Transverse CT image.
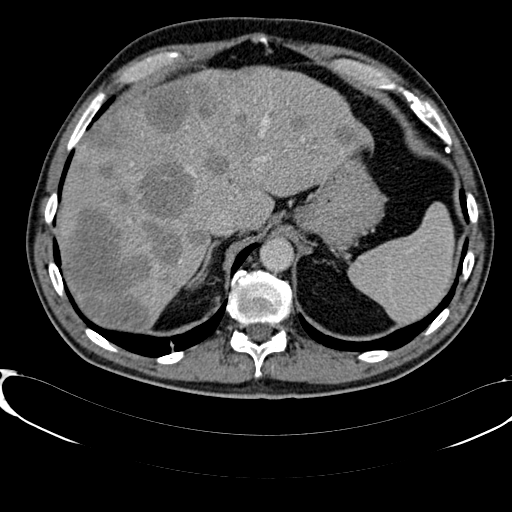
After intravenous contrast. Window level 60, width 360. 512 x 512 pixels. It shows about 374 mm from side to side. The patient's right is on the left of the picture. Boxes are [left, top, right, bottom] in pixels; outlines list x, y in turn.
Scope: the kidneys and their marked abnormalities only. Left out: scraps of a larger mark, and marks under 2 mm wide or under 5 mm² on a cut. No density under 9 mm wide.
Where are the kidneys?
No kidney is on this slice, which lies less than 3 cm above the level of the kidneys.
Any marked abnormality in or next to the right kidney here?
No.
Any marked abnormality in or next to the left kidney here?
No.